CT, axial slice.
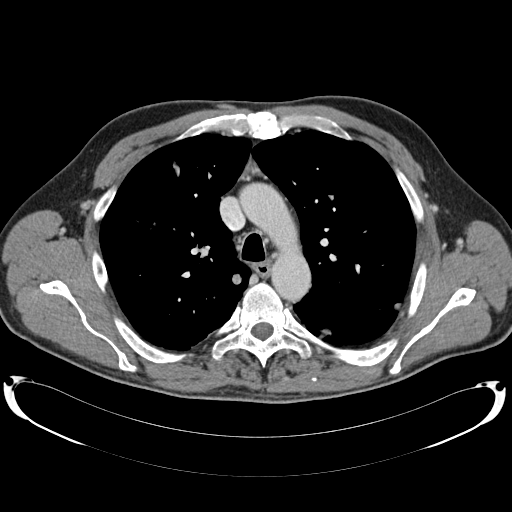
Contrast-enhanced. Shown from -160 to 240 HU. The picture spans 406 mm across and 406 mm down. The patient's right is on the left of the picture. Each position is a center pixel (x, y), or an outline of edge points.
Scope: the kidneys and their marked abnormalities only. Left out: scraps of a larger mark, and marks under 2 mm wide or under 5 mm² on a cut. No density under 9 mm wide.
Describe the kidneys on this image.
No kidney is on this slice, which lies about 21 cm above the level of the kidneys.